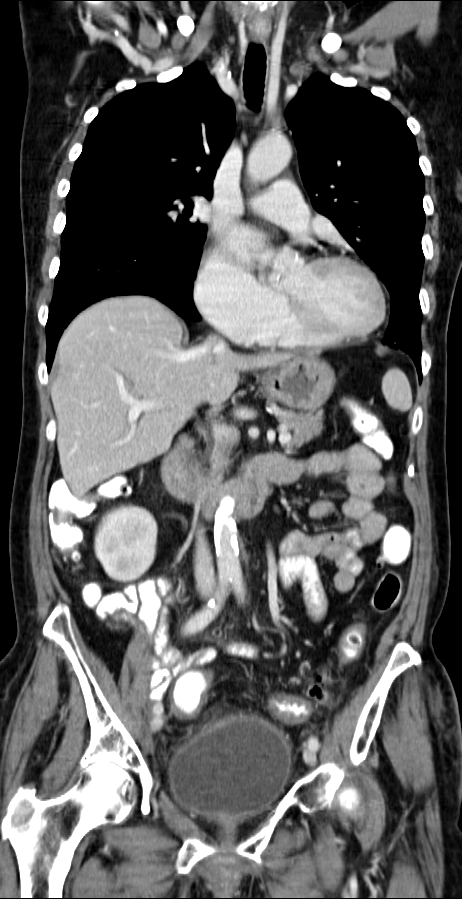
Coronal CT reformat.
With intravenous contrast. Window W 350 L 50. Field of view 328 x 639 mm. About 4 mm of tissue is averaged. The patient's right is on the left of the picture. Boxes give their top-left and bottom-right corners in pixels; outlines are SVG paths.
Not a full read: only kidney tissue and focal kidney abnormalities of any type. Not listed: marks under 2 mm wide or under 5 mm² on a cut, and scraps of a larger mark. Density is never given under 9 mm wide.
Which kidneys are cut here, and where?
The right renal parenchyma is at x1=93 y1=506 x2=160 y2=584. The left kidney is not seen on this cut.
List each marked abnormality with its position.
No abnormality is recorded in the right kidney on this cut.